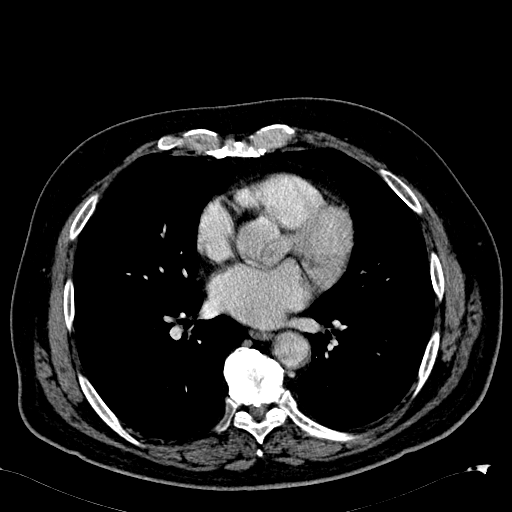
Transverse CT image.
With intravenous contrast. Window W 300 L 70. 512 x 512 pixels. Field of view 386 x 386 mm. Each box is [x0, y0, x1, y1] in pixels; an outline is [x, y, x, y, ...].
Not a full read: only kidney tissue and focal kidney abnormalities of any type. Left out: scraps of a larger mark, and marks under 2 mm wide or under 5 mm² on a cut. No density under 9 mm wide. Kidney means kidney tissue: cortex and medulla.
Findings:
The slice lies above the level of the kidney, by roughly 15 cm; no kidney tissue is cut.